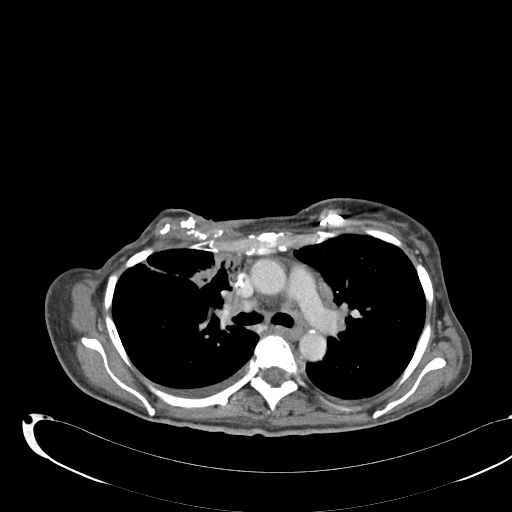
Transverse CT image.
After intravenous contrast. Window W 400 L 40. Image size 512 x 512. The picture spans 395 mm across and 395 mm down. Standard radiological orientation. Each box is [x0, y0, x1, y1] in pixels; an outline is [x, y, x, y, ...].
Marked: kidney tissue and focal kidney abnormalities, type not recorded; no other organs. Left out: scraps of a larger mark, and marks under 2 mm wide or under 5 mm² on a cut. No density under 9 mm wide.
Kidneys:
No kidney is on this slice, which lies about 13 cm above the level of the kidneys.